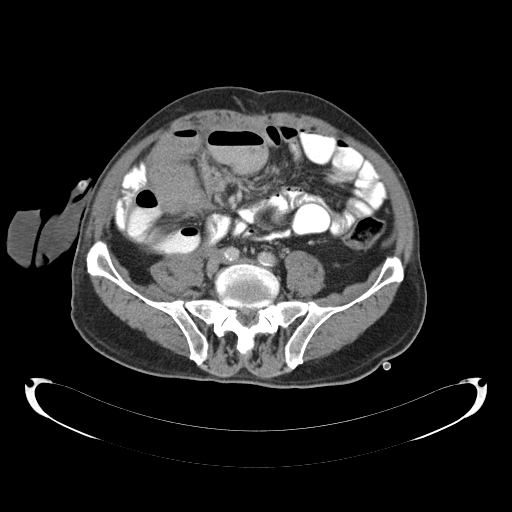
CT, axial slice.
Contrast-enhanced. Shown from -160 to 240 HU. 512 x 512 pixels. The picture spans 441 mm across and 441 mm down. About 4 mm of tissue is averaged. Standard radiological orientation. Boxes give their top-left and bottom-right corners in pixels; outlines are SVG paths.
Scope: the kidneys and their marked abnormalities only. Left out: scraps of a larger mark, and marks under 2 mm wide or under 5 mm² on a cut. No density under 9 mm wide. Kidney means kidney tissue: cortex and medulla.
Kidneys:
The slice lies below the level of the kidneys, by less than 3 cm; no kidney tissue is cut.